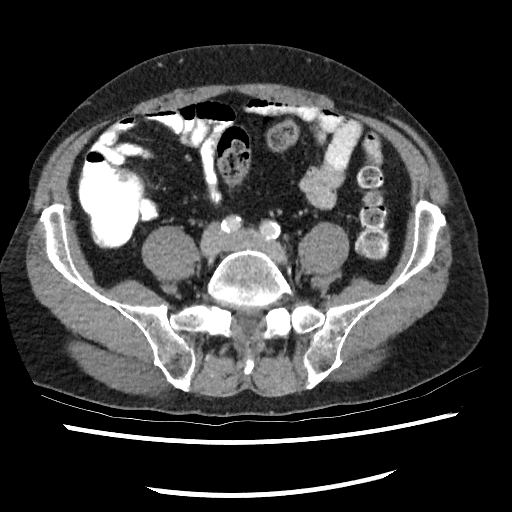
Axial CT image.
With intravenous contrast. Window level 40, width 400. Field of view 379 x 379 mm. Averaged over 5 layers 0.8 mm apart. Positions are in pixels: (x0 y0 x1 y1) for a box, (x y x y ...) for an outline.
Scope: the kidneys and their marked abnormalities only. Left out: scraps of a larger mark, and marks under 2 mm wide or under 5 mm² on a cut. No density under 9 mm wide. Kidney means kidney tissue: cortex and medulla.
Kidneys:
No kidney is on this slice, which lies roughly 7 cm below the level of the kidneys.